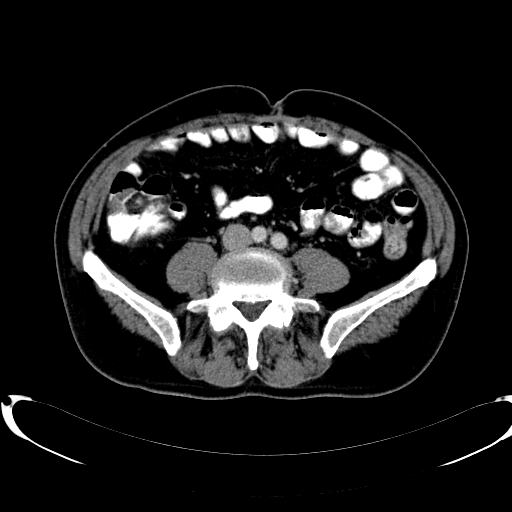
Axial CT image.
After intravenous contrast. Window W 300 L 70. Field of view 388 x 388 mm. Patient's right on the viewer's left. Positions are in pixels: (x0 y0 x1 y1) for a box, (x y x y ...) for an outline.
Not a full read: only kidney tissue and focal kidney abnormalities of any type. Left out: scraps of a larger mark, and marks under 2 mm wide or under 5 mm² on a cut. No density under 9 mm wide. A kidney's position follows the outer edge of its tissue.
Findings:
The slice lies below the level of the kidneys, by less than 3 cm; no kidney tissue is cut.